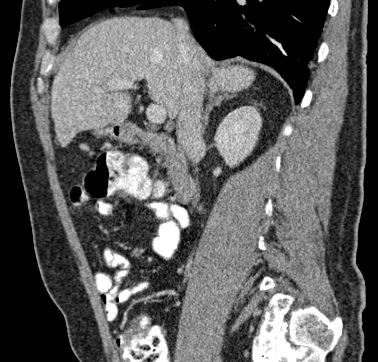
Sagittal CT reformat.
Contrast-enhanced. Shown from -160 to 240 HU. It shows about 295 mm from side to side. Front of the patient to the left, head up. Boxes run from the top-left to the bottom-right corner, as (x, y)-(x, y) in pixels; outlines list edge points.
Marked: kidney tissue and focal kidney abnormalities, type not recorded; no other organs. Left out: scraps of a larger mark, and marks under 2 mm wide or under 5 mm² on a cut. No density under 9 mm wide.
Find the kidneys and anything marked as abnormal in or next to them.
Right kidney tissue: outline (240, 107) (255, 107) (257, 109) (257, 111) (260, 114) (260, 130) (252, 149) (243, 160) (232, 165) (226, 163) (221, 156) (215, 144) (215, 138) (219, 126) (223, 123) (227, 116) (235, 109).
No abnormality is recorded in the right kidney on this cut.